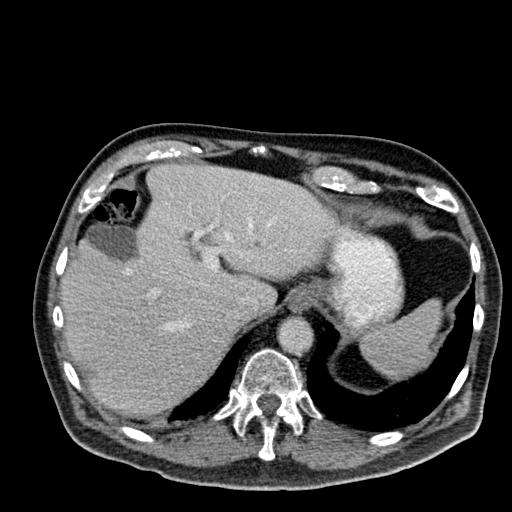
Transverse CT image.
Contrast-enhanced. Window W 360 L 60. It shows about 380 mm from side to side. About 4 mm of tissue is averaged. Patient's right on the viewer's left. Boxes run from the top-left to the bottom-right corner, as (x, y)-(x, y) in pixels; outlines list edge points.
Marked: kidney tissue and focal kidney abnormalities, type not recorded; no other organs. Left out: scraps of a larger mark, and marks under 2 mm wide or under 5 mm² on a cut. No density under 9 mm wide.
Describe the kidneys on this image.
The slice lies above the level of the kidney, by roughly 4 cm; no kidney tissue is cut.